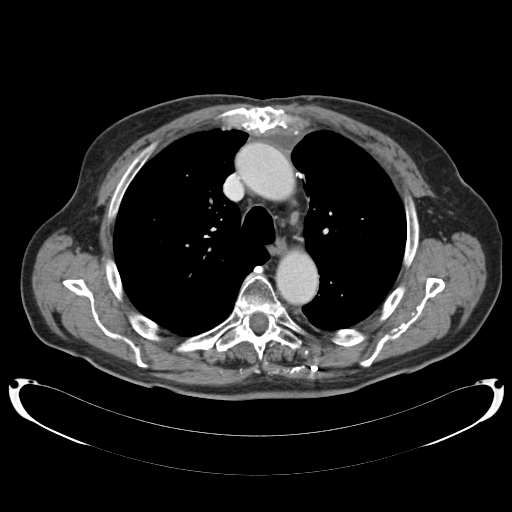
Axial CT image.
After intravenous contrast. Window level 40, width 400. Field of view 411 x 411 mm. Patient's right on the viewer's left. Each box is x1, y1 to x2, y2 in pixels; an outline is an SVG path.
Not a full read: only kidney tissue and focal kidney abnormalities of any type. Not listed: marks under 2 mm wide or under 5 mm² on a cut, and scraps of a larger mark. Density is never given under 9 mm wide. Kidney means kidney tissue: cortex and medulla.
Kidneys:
The slice lies above the level of the kidneys, by roughly 19 cm; no kidney tissue is cut.